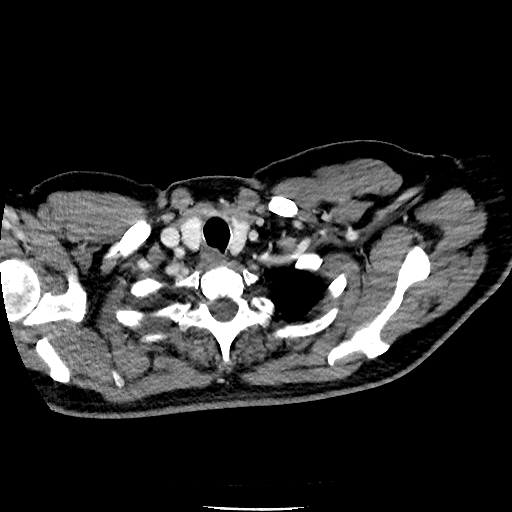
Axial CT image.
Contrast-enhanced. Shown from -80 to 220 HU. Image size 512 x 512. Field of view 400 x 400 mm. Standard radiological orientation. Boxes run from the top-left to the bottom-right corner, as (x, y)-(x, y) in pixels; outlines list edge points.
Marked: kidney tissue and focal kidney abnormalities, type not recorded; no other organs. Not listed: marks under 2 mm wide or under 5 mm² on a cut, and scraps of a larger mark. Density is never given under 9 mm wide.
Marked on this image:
The slice lies above the level of the kidney, by about 23 cm; no kidney tissue is cut.